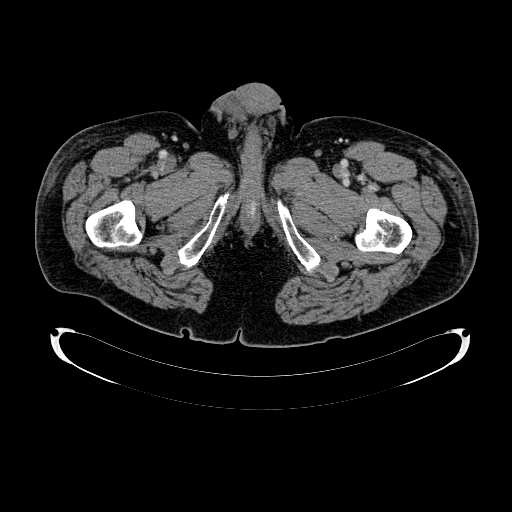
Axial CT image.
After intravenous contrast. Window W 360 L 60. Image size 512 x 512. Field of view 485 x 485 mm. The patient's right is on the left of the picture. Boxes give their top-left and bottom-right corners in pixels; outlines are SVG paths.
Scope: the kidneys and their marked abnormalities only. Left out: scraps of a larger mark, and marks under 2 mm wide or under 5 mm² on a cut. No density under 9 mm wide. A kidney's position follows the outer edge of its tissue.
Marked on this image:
No kidney is on this slice, which lies roughly 22 cm below the level of the kidneys.